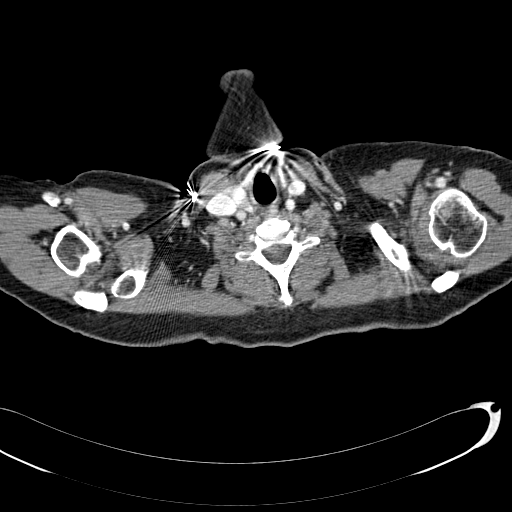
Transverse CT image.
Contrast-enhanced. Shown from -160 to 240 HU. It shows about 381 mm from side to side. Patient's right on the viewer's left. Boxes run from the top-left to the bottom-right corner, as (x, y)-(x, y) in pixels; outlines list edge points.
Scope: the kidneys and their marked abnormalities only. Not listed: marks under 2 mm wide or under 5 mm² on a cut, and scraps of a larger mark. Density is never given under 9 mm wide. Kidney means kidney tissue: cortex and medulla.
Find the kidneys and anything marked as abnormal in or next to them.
The slice lies above the level of the kidneys, by roughly 29 cm; no kidney tissue is cut.